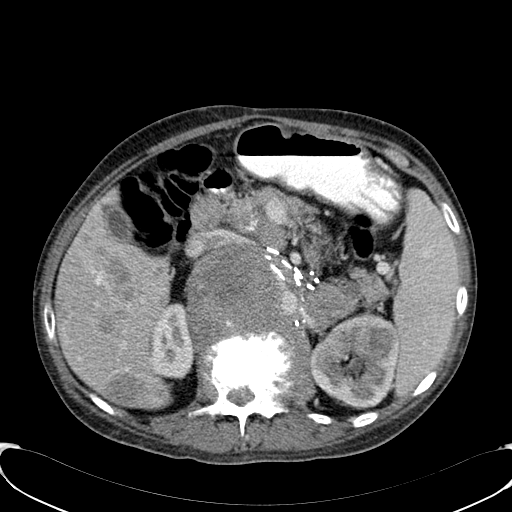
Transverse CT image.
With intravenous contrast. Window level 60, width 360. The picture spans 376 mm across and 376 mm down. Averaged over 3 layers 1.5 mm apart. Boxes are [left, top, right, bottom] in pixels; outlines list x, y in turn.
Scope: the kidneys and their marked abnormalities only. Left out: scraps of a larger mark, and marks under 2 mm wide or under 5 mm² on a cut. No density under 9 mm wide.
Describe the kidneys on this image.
The right renal parenchyma is at [150, 303, 195, 379]; the slice crosses its upper pole. The left renal parenchyma is at [309, 315, 400, 409].
No focal abnormality is marked in either kidney on this image.